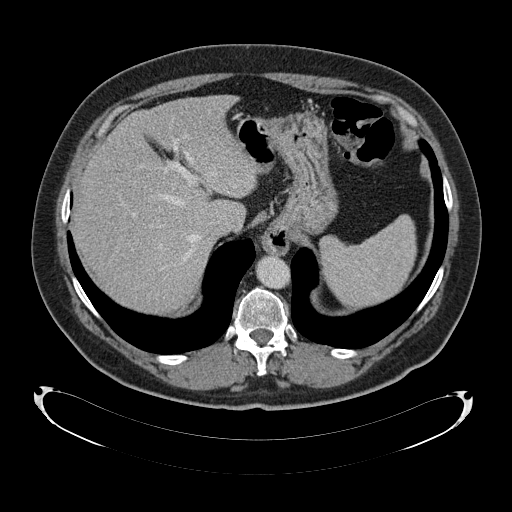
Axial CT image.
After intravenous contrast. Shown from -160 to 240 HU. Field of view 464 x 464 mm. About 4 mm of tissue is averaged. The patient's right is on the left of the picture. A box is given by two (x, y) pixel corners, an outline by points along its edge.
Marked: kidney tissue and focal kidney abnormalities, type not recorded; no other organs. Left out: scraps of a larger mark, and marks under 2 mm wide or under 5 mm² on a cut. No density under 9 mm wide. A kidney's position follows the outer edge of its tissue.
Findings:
This slice is roughly 4 cm above the level of the kidneys and shows no kidney.